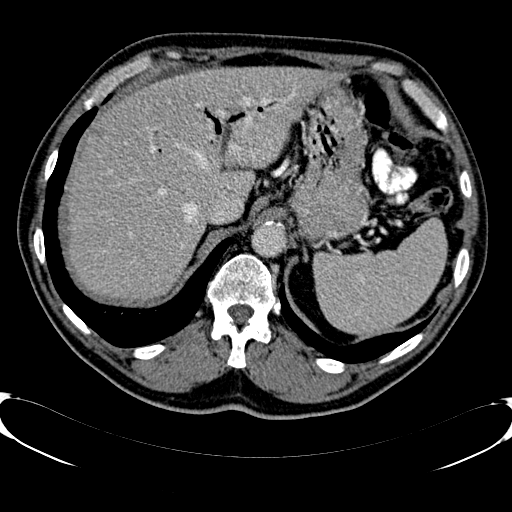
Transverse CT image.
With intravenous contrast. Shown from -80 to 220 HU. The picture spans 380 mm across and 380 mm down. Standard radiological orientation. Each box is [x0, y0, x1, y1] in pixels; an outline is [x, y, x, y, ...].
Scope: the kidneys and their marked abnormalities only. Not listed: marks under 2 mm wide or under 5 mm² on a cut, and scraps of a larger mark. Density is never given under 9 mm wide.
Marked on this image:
The slice lies above the level of the kidneys, by less than 3 cm; no kidney tissue is cut.